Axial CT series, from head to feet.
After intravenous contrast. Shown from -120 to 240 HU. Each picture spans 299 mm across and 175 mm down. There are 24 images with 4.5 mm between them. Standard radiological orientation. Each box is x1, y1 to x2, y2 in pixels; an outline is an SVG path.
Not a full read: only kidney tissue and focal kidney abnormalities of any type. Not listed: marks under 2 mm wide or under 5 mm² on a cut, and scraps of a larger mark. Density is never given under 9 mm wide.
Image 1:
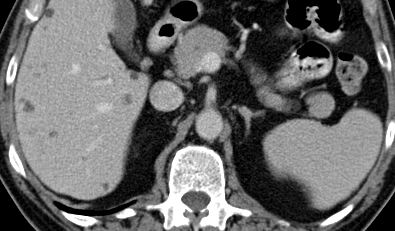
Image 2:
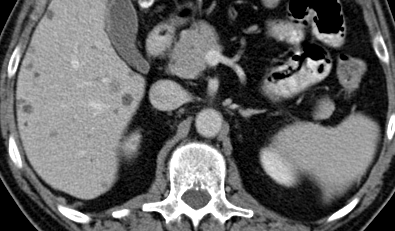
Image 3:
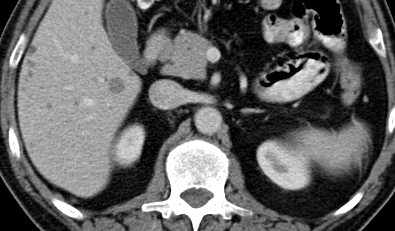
The left kidney comes into view on image 2. Right kidney: first seen on image 2. On image 2, right kidney x1=122 y1=131 x2=142 y2=158 and left kidney x1=260 y1=147 x2=297 y2=187. No abnormality is marked on images 1 to 3.
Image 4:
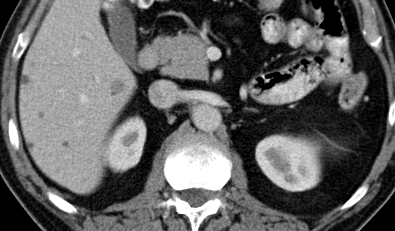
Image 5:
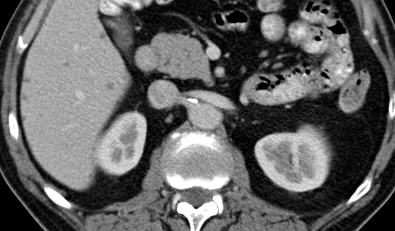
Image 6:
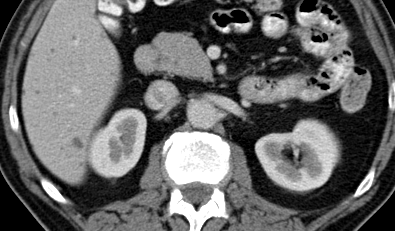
On image 6, right kidney x1=87 y1=106 x2=149 y2=179 and left kidney x1=253 y1=117 x2=342 y2=193. No abnormality is marked on images 4 to 6.
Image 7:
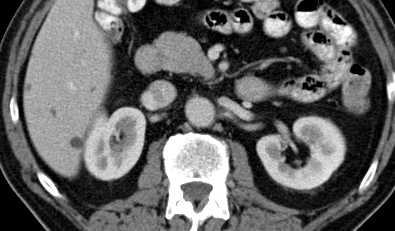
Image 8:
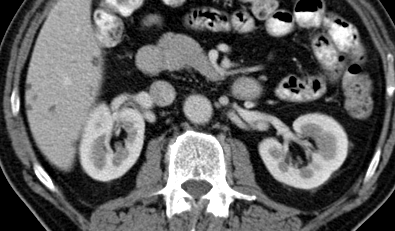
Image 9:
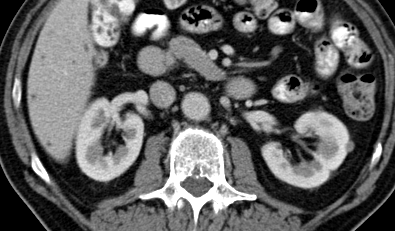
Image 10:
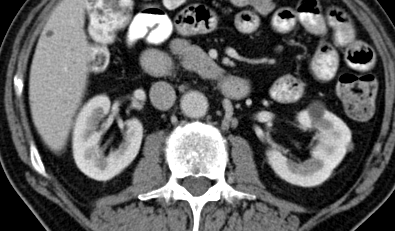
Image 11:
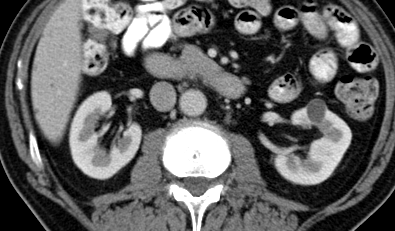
Image 11: right kidney x1=68 y1=90 x2=144 y2=181 and left kidney outline M306 107L308 110V115L313 122H319L323 118L325 111L327 109L340 117L347 124V126L352 132L350 146L342 158L340 164L327 179L317 184H300L283 177L279 174L276 169L274 162V158L276 156H294L301 158L305 157L312 148L313 144L320 137V131L315 126L302 127L301 125L294 123L292 119L293 114Z. The left kidney has an abnormality of 9 by 7 mm, posterolateral part, at the junction of the interpolar region and upper pole, seen on image 9, x1=327 y1=168 x2=340 y2=180. Abnormality of the left kidney, lateral interpolar region, 8 by 7 mm, seen from image 9 to 10; on image 9 it is at x1=344 y1=140 x2=356 y2=152. Another abnormality on the left continues beyond image 11.
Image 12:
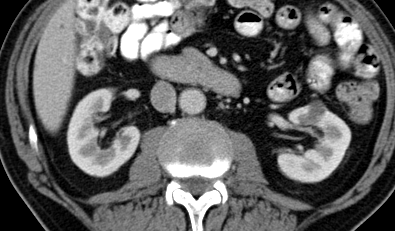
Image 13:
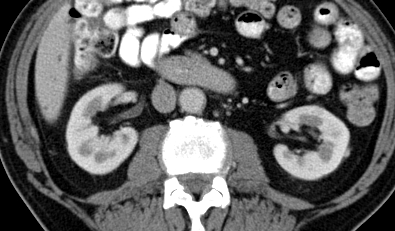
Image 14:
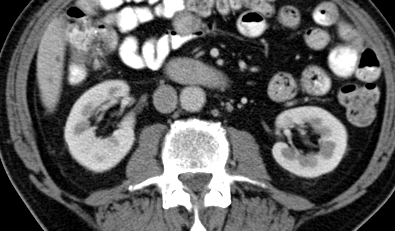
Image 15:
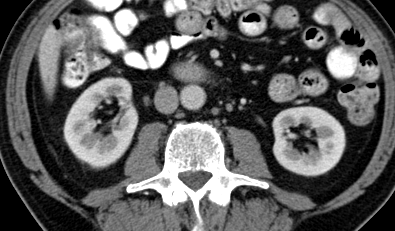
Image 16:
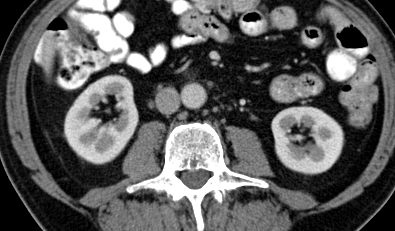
Image 16: right kidney x1=63 y1=73 x2=140 y2=166 and left kidney x1=269 y1=105 x2=345 y2=176. The left kidney has an abnormality of 18 by 14 mm, anterior part, at the junction of the lower pole and interpolar region, on images 10 to 12, widest on image 11 at x1=306 y1=98 x2=327 y2=124; average density 15 HU, close to water in density.
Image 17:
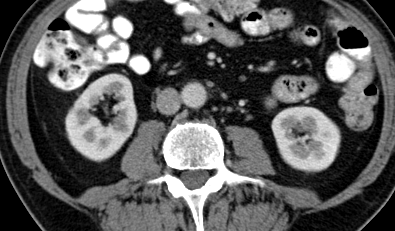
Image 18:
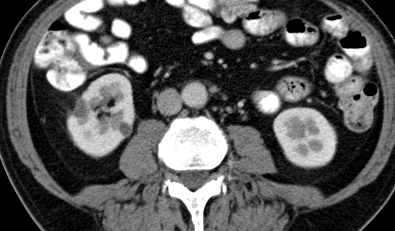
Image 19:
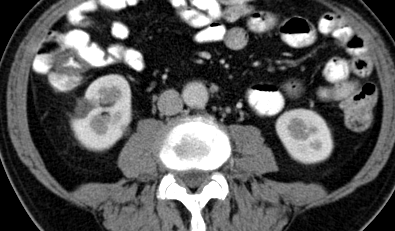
Image 18: right kidney outline M110 73H117L122 75L126 77L128 81L131 83L132 106L134 107L135 117L134 121L132 122V127L126 123H122L120 125L121 132L127 138L121 141L117 148L112 150L110 153L106 154L105 156L95 157L92 154L86 153L84 150H82L79 146L74 143L68 128L69 113L74 111V114L78 118L83 120L86 119L88 115L87 106L82 99L78 101L77 99L84 93L94 80Z and left kidney x1=271 y1=106 x2=339 y2=170. 10 by 8 mm abnormality of the right kidney, posteromedial part, at the junction of the lower pole and interpolar region, seen from image 17 to 19; on image 18 it is at x1=119 y1=122 x2=132 y2=137. Another abnormality on the right continues beyond image 19.
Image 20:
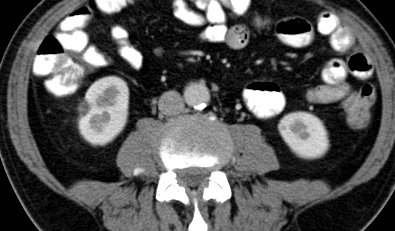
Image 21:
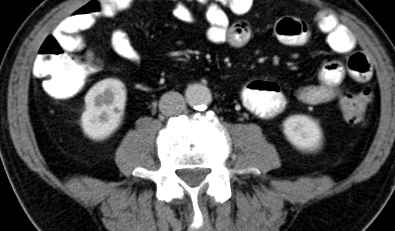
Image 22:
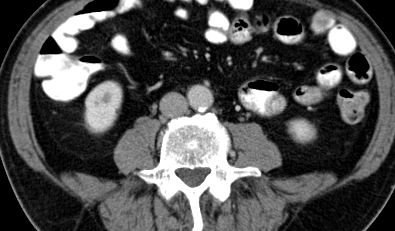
On image 22, right kidney x1=84 y1=78 x2=124 y2=135 and left kidney x1=287 y1=117 x2=318 y2=145. 16 by 14 mm abnormality of the right kidney, lateral lower pole, on images 18 to 20, widest on image 19 at x1=74 y1=97 x2=94 y2=119; about 20 HU inside, hypodense to the adjacent parenchyma (140 HU). The left kidney has an abnormality of 6 by 4 mm, medial lower pole, on image 20 at x1=280 y1=125 x2=287 y2=131. Abnormality of the right kidney, medial lower pole, 6 by 4 mm, on images 21 to 22, widest on image 21 at x1=113 y1=107 x2=120 y2=114. Left kidney: last seen on image 22.
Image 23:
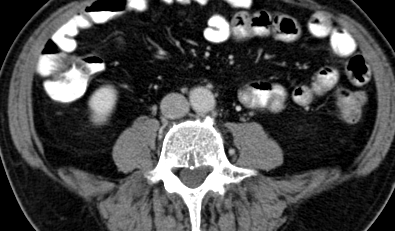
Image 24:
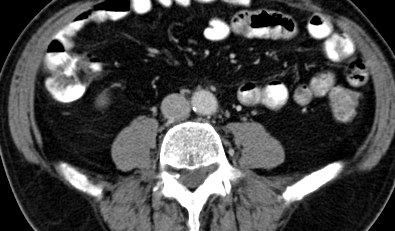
Right kidney: last seen on image 23.
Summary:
Right kidney: about 11 cm long, about 160 mL of kidney tissue, three marked abnormalities.
The left kidney measures about 10.5 cm from pole to pole (tissue volume about 150 mL), with four marked abnormalities.